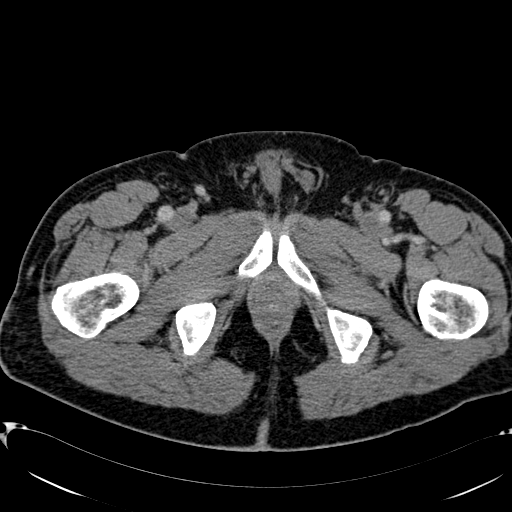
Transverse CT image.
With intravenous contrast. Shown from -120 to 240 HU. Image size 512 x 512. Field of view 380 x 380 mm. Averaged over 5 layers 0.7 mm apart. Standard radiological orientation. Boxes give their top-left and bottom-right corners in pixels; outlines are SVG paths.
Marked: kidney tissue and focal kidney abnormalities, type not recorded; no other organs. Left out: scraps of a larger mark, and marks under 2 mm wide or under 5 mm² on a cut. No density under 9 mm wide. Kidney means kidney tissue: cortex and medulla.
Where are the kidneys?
No kidney is on this slice, which lies roughly 23 cm below the level of the kidney.
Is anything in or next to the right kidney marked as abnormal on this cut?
No.
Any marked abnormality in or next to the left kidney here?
No.